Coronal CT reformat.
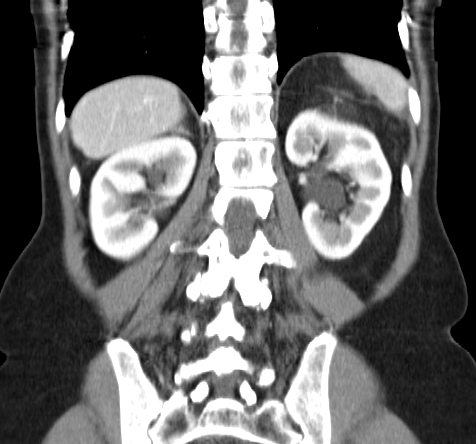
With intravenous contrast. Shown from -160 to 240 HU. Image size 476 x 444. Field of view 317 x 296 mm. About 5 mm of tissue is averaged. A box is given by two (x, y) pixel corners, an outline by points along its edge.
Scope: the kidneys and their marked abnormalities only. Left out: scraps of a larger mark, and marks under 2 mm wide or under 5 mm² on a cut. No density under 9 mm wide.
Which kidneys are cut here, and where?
Right kidney tissue: (88, 135)-(198, 260). Left kidney (283, 109)-(394, 262).
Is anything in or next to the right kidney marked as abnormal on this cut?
No. No focal abnormality is marked in the right kidney on this image.
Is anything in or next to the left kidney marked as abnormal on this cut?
No. No focal abnormality is marked in the left kidney on this image.